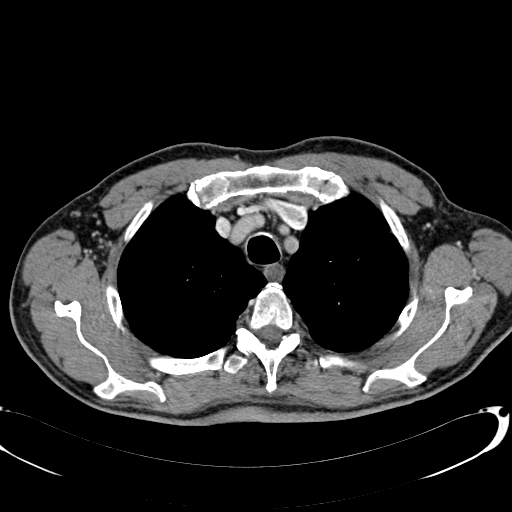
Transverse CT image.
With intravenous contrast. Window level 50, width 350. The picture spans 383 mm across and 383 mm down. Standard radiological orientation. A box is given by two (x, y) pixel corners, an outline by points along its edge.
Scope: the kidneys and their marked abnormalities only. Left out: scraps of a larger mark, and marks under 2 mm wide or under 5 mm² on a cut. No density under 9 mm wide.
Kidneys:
This slice is roughly 26 cm above the level of the kidneys and shows no kidney.